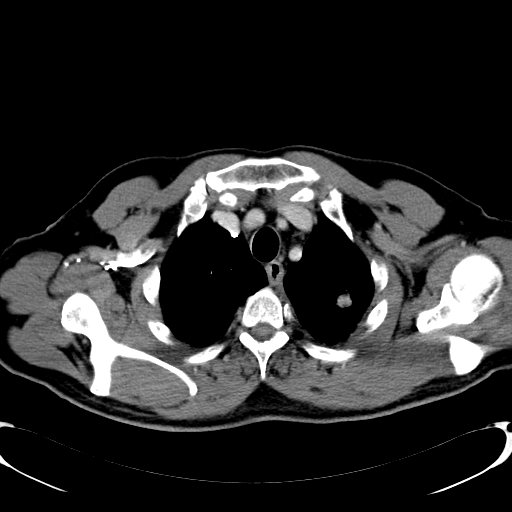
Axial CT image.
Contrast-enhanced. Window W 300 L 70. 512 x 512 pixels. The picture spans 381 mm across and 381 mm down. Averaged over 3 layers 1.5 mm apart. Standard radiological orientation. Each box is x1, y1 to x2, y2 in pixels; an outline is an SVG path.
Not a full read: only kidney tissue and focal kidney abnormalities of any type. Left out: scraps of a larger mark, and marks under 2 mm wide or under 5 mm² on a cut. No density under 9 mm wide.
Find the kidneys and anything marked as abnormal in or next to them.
This slice is about 25 cm above the level of the kidneys and shows no kidney.